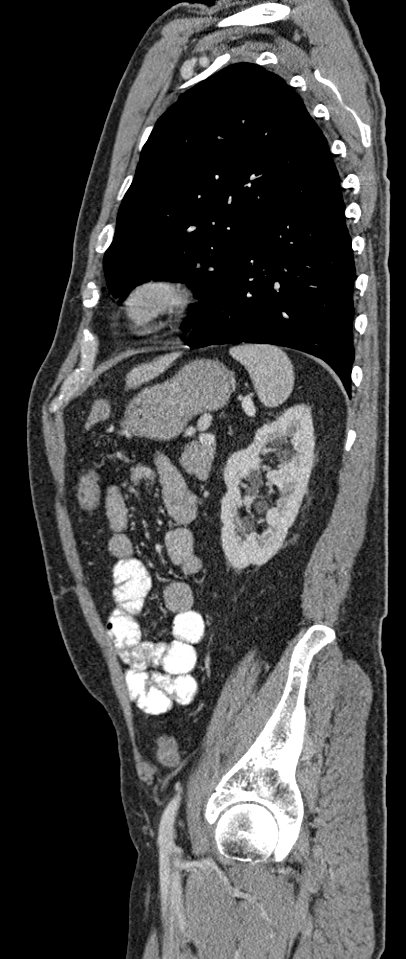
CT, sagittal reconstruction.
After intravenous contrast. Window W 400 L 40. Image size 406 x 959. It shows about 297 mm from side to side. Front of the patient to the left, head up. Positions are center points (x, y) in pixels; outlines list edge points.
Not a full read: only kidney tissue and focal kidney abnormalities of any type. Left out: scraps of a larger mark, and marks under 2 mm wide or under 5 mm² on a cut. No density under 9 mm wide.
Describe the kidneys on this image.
Left kidney tissue: outline (299, 405) (307, 406) (311, 410) (313, 436) (315, 438) (315, 456) (313, 460) (311, 476) (308, 481) (307, 492) (298, 510) (296, 520) (287, 532) (285, 541) (281, 549) (262, 566) (250, 565) (244, 569) (237, 570) (226, 559) (226, 555) (222, 544) (223, 523) (220, 518) (220, 513) (222, 511) (222, 502) (228, 493) (224, 480) (224, 469) (230, 457) (236, 451) (246, 448) (255, 439) (256, 432) (260, 428) (279, 418) (286, 410).
[{"finding": "area marked in the renal sinus", "kidney": "left", "notes": "as with every area marked in the sinus, lesion and collecting system are not told apart", "location": "center (250, 493)"},
{"finding": "area marked in the renal sinus", "kidney": "left", "location": "center (253, 478)"},
{"finding": "area marked in the renal sinus", "kidney": "left", "density": "about -5 HU inside, close to water in density, darker than the nearby kidney tissue (about 130 HU)", "location": "center (261, 507)"}]